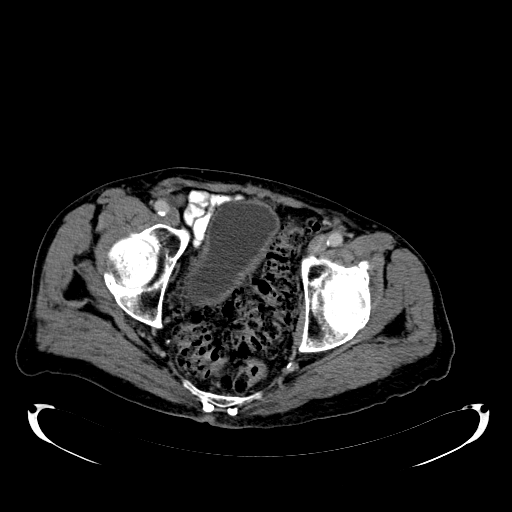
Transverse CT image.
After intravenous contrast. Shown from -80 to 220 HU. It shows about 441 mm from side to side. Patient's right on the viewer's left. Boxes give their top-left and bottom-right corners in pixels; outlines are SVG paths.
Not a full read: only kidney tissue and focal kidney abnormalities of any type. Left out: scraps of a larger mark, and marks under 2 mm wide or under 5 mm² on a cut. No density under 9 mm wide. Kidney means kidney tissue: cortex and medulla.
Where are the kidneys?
No kidney is on this slice, which lies about 11 cm below the level of the kidneys.
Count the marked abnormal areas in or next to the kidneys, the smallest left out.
None.